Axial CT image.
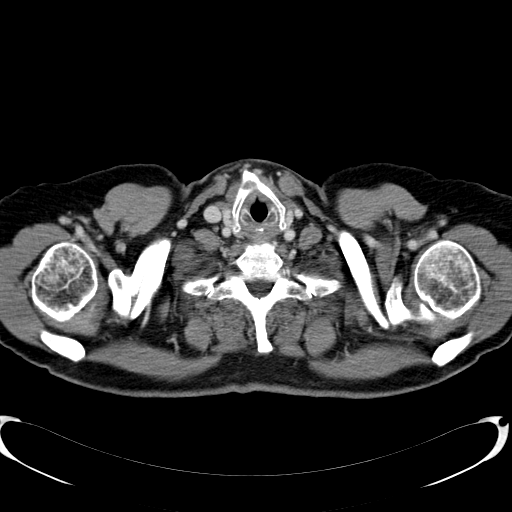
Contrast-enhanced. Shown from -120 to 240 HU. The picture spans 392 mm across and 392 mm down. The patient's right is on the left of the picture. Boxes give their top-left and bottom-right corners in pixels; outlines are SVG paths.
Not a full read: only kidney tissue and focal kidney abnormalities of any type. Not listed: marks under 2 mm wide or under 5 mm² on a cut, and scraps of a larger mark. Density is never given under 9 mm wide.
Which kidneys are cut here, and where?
The slice lies above the level of the kidneys, by about 28 cm; no kidney tissue is cut.
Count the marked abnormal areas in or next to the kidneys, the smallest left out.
None.